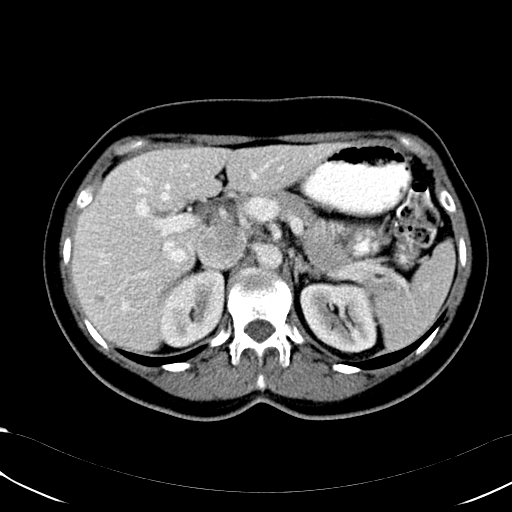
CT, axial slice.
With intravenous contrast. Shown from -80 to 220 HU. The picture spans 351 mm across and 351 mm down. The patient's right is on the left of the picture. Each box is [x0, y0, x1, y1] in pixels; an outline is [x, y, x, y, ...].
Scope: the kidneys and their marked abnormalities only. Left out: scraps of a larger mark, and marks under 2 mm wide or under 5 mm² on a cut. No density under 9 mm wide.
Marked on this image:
The right renal parenchyma is at [157, 269, 227, 349], cut through its upper pole. Left kidney [298, 282, 379, 354], cut through its upper pole.
No abnormality is recorded in either kidney on this cut.